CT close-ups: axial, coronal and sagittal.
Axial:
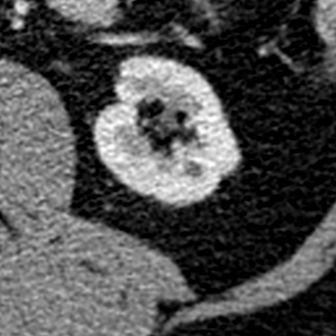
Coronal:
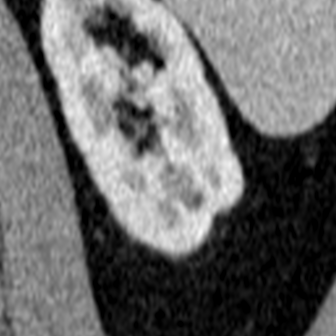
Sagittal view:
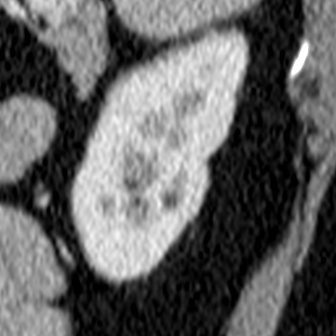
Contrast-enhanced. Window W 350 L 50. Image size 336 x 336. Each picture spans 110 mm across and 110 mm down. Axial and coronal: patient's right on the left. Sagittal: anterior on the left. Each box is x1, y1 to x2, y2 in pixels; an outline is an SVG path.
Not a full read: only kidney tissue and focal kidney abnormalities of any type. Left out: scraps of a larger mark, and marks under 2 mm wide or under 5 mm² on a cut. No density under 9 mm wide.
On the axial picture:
Left kidney tissue: outline M138 56L172 58L178 63L192 69L203 77L221 103V111L229 125V132L242 153V162L229 173L225 174L219 180L216 188L200 202H170L168 200H154L146 197L134 187L126 184L120 176H115L99 158L93 146V133L98 125V118L112 105H127L135 112L133 120L145 150L160 154L170 150L187 148L196 152L203 143V141L190 123V115L185 113L178 103L162 95H152L145 100L131 103L119 94L120 66L127 59L136 58Z.
7 by 6 mm focal lesion of the left kidney, posterolateral part, at x1=183 y1=158 x2=205 y2=181.
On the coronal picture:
Left kidney tissue: outline M46 0H156L171 14L182 29L191 51L197 57L196 63L201 76L218 102L227 141L242 172V191L233 200L232 205L222 213L214 227L191 248L172 249L133 235L128 231L121 218L111 209L95 171L73 137L59 106L58 75L55 67L47 63L43 40V13Z (cut off by the picture's edge).
7 by 5 mm focal lesion of the left kidney, lateral lower pole, at x1=184 y1=191 x2=206 y2=214.
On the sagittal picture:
Left kidney tissue: outline M219 37H228L241 42L248 48V52L243 67V73L234 92L231 109L222 137L206 162V187L202 205L183 233L160 251L139 279L117 282L111 281L101 270L89 246L79 237L73 220V204L77 176L80 172V168L89 158L90 145L94 140V131L100 113L101 103L116 89L128 71L143 64H170L173 63L165 58L186 54L192 48Z.
- The left kidney has a focal lesion of 6 by 5 mm, posterior lower pole, at x1=160 y1=191 x2=180 y2=213.
The focal lesion at x1=183 y1=158 x2=205 y2=181 (axial), x1=184 y1=191 x2=206 y2=214 (coronal) and x1=160 y1=191 x2=180 y2=213 (sagittal) is one and the same: left kidney, posterolateral lower pole, 6 mm wide, 6 mm deep and 6 mm tall on these cuts.